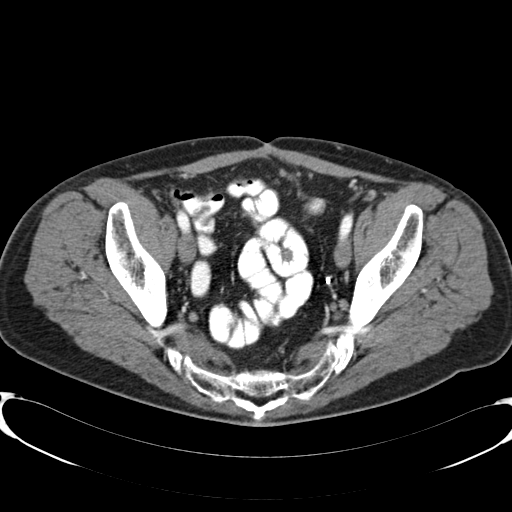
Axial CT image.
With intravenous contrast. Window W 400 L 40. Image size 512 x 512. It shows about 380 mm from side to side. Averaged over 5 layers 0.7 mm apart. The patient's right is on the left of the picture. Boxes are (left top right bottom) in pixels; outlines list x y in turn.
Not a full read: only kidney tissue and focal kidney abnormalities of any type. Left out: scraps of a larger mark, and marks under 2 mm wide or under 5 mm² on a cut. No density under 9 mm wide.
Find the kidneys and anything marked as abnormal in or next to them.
This slice is roughly 14 cm below the level of the kidneys and shows no kidney.